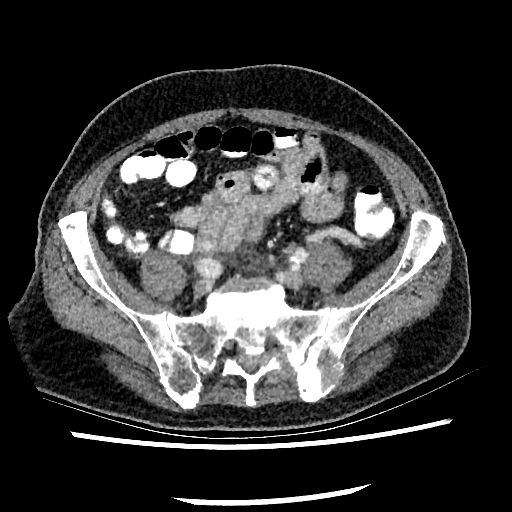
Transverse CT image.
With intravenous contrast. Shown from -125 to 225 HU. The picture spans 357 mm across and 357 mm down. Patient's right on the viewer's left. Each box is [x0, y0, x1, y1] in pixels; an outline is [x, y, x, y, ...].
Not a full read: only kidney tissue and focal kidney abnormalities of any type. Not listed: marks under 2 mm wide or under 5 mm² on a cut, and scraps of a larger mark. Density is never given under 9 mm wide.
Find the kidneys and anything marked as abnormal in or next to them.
This slice is less than 3 cm below the level of the kidneys and shows no kidney.